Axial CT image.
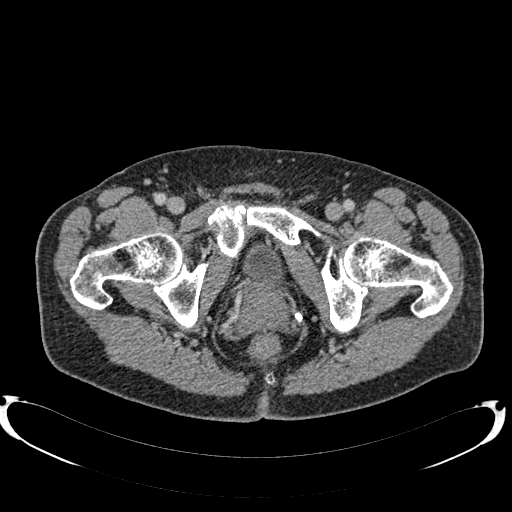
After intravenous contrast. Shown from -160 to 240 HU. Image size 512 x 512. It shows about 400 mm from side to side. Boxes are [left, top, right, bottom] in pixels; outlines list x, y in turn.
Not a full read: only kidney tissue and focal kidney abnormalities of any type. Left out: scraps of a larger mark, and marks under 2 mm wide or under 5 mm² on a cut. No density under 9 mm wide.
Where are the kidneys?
This slice is about 18 cm below the level of the kidneys and shows no kidney.
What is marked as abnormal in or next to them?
None.